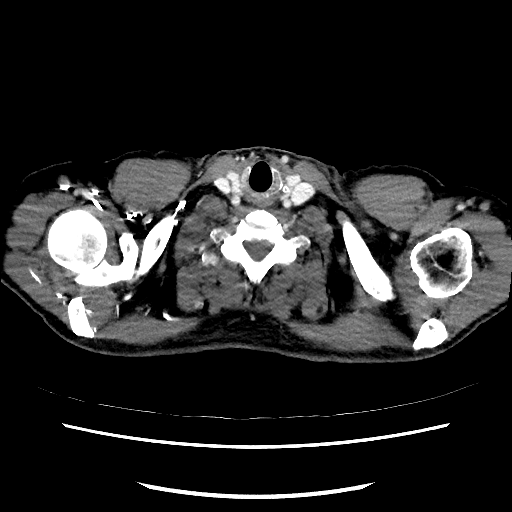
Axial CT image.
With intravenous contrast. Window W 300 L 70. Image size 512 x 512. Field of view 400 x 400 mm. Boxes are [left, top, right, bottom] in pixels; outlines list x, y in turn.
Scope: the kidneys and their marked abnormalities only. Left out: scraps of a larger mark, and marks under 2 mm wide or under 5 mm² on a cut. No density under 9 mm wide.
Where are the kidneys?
This slice is roughly 27 cm above the level of the kidneys and shows no kidney.
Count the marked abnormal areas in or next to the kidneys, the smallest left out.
None.